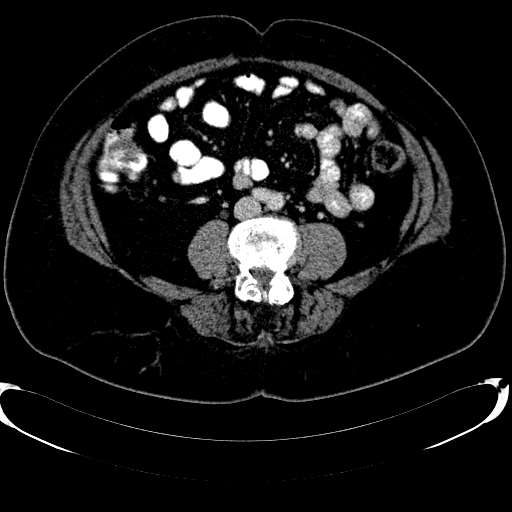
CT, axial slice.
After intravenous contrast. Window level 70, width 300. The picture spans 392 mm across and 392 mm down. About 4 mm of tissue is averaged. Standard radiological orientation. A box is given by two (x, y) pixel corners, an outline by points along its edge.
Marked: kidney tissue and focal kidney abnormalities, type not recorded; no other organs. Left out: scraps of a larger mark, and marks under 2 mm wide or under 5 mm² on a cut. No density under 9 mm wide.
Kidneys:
The slice lies below the level of the kidneys, by less than 3 cm; no kidney tissue is cut.